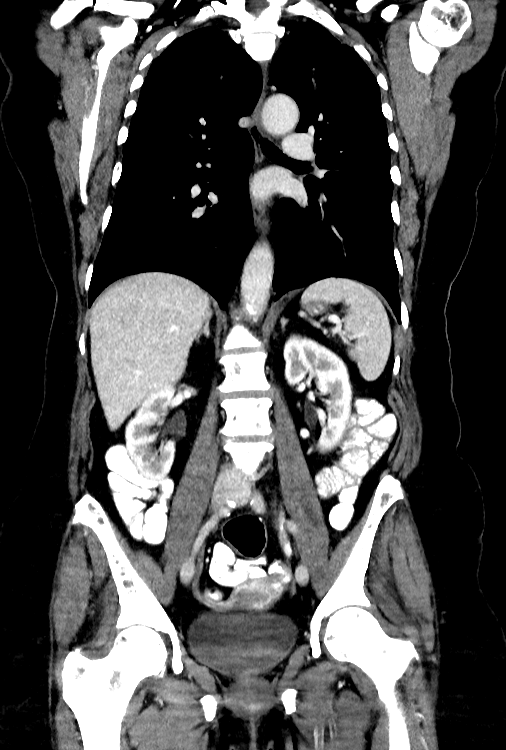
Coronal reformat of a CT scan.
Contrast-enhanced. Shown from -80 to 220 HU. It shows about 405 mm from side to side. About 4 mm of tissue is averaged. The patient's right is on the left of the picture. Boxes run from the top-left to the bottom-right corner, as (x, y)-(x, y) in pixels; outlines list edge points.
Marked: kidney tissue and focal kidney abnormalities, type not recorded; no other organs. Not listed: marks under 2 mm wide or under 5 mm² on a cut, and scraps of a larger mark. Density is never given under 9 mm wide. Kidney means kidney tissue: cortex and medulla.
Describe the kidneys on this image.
Right kidney tissue: (124, 385)-(178, 483). Left kidney tissue: (281, 334)-(354, 454).
No focal abnormality is marked in the left kidney on this image.